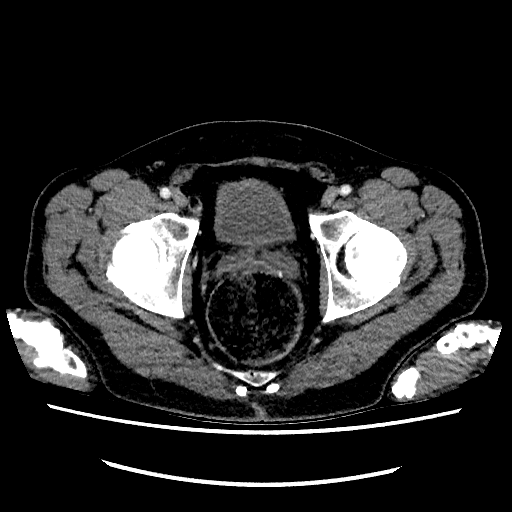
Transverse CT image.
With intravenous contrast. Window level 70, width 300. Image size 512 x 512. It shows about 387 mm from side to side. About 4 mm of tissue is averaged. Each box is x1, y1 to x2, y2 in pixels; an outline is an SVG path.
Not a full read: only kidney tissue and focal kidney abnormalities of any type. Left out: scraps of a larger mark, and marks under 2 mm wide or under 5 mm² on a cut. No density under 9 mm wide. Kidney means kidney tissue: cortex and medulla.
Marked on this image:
The slice lies below the level of the kidney, by roughly 17 cm; no kidney tissue is cut.